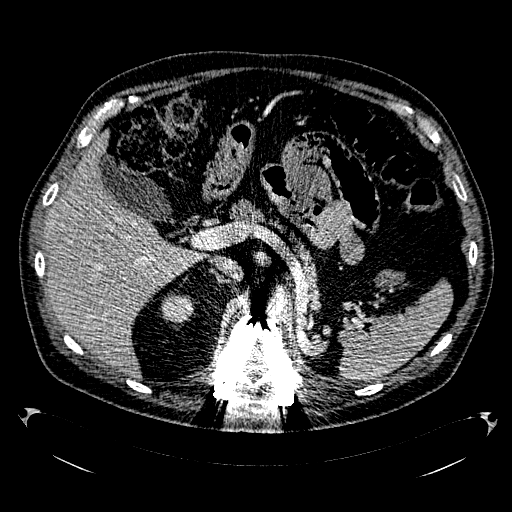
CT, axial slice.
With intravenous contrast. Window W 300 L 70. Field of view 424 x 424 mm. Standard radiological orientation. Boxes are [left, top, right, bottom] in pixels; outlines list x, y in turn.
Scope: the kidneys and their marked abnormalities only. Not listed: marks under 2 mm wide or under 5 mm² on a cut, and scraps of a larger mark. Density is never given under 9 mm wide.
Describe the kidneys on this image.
Right kidney tissue: [159, 294, 194, 322], at the level of its upper third. No left kidney on this image.
The right kidney shows no marked abnormality here.